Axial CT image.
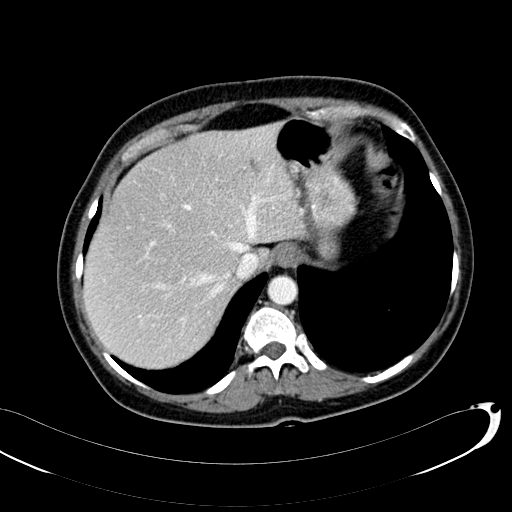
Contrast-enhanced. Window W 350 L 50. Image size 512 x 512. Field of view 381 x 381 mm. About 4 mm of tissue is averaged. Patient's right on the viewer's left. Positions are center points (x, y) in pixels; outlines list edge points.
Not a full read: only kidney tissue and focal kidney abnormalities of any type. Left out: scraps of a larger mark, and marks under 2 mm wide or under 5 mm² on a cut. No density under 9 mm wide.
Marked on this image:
No kidney is on this slice, which lies about 5 cm above the level of the kidneys.